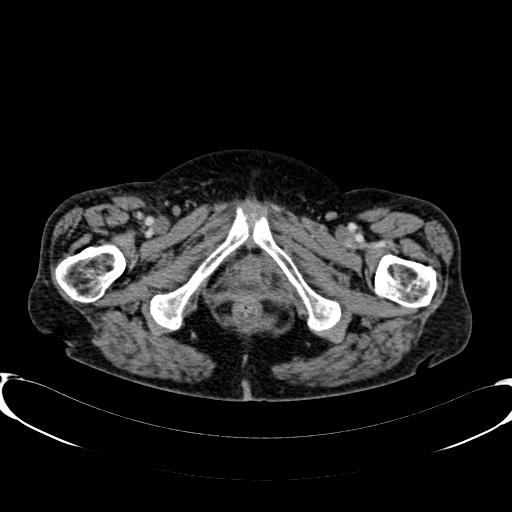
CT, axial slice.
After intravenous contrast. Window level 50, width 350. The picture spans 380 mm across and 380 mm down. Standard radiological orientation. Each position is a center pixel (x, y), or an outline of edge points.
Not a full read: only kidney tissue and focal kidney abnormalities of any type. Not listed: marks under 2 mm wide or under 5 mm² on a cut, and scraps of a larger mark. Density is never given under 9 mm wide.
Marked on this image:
No kidney is on this slice, which lies about 17 cm below the level of the kidney.